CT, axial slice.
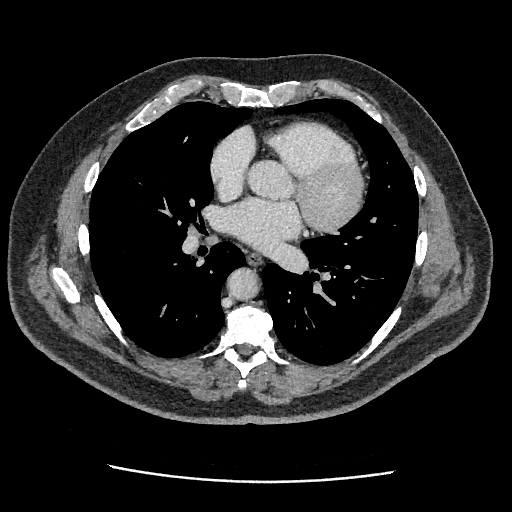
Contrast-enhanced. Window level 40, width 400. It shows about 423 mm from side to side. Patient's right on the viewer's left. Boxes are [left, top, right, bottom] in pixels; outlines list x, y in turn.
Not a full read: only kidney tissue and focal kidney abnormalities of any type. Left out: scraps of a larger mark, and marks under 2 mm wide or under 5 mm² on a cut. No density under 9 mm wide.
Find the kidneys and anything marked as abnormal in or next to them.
This slice is about 12 cm above the level of the kidneys and shows no kidney.